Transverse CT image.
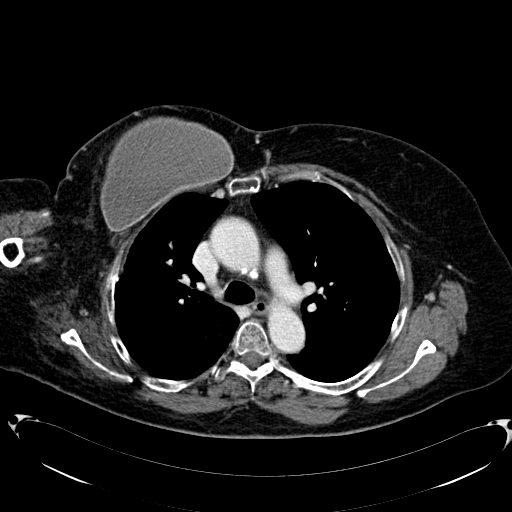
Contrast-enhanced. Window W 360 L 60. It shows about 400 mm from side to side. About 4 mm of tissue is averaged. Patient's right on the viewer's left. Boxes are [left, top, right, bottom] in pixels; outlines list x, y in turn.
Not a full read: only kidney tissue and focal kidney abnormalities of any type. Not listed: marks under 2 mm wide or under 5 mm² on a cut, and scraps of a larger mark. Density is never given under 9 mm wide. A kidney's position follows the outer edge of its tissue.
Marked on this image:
No kidney is on this slice, which lies roughly 18 cm above the level of the kidneys.